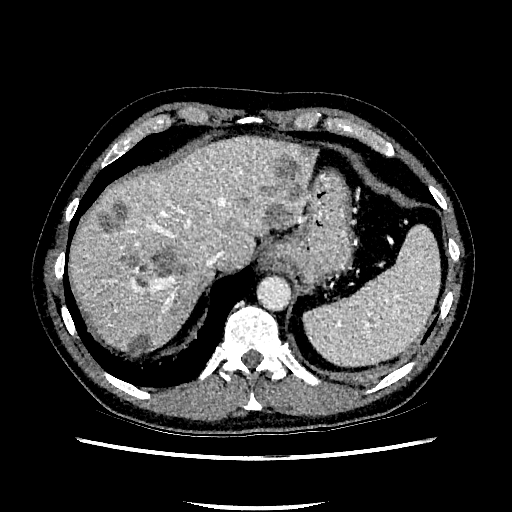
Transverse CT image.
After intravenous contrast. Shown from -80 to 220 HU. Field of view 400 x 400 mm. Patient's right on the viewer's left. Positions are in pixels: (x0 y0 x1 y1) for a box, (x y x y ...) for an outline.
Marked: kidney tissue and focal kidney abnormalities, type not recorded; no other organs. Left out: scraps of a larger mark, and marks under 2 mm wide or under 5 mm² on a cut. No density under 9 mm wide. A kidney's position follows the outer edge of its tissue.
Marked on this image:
No kidney is on this slice, which lies about 4 cm above the level of the kidneys.